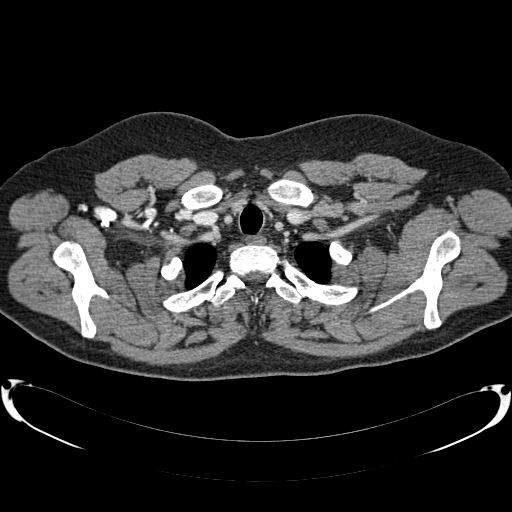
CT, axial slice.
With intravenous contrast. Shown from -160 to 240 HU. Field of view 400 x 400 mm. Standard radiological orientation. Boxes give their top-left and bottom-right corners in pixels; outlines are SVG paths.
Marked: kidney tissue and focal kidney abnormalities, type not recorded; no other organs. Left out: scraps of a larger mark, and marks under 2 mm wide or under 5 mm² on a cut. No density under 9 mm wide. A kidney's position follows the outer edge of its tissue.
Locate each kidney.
This slice is roughly 27 cm above the level of the kidneys and shows no kidney.
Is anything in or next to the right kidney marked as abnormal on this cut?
No.
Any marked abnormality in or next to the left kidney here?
No.